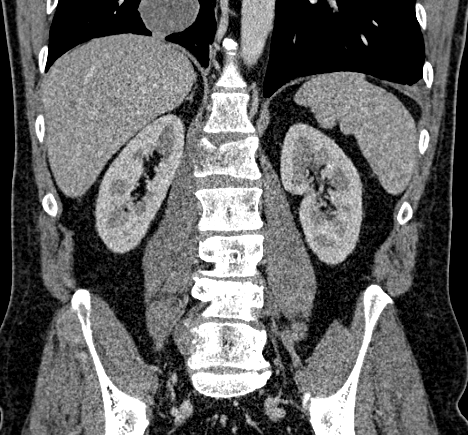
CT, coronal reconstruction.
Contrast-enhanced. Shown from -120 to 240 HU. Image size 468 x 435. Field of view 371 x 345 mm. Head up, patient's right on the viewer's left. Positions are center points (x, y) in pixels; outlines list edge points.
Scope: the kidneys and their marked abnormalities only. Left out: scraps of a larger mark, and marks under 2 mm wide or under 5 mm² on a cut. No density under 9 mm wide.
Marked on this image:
Right kidney tissue: outline (167, 115) (179, 117) (184, 125) (184, 151) (182, 158) (180, 160) (179, 168) (173, 177) (173, 181) (164, 201) (161, 203) (146, 233) (137, 246) (133, 250) (125, 253) (113, 252) (101, 238) (96, 228) (95, 208) (98, 200) (99, 188) (103, 181) (102, 179) (123, 148) (129, 145) (147, 125). Left kidney tissue: outline (295, 123) (306, 123) (333, 140) (356, 167) (362, 183) (362, 223) (359, 240) (353, 249) (337, 265) (328, 265) (319, 259) (306, 243) (304, 235) (302, 233) (299, 215) (300, 205) (302, 203) (302, 198) (304, 197) (302, 195) (292, 194) (288, 192) (283, 187) (281, 181) (280, 162) (284, 140) (287, 133).
[{"finding": "abnormality", "kidney": "left", "site": "medial lower third", "size": "6 x 3 mm", "location": "center (319, 239)"}]
No abnormality is recorded in the right kidney on this cut.